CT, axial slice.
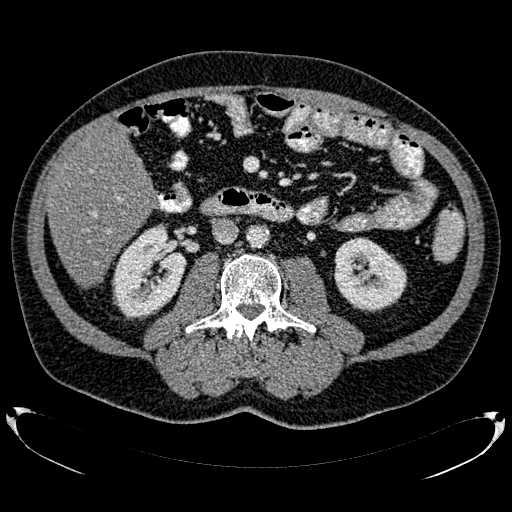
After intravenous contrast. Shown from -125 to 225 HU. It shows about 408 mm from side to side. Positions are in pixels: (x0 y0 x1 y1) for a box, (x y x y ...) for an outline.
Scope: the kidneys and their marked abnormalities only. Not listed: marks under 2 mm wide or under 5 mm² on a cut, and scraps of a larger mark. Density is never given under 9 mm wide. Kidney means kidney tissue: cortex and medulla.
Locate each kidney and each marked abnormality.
Right kidney (112 224 188 319). The left renal parenchyma is at (333 236 408 311).
No focal abnormality is marked in either kidney on this image.